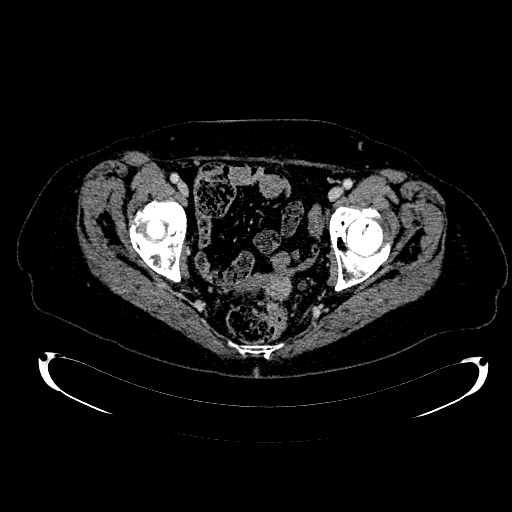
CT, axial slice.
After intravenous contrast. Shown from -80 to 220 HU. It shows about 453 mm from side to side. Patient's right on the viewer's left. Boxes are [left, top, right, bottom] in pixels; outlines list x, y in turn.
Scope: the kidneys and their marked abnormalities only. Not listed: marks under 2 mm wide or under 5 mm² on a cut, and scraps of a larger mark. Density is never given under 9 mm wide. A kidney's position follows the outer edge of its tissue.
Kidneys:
This slice is about 13 cm below the level of the kidneys and shows no kidney.